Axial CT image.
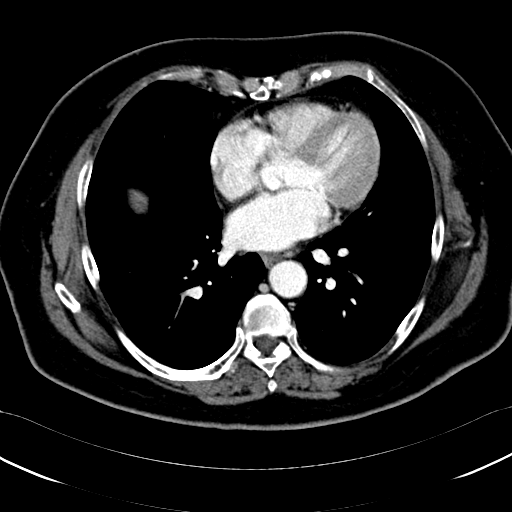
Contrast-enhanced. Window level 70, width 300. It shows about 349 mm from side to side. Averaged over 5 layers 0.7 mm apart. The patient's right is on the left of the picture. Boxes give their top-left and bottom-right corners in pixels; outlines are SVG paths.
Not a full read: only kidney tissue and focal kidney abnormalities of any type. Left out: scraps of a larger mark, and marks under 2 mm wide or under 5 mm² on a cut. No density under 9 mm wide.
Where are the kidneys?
The slice lies above the level of the kidneys, by about 8 cm; no kidney tissue is cut.
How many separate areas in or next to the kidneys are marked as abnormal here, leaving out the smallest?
None.